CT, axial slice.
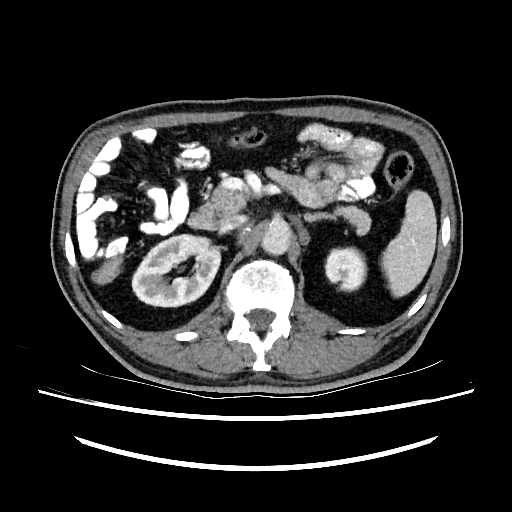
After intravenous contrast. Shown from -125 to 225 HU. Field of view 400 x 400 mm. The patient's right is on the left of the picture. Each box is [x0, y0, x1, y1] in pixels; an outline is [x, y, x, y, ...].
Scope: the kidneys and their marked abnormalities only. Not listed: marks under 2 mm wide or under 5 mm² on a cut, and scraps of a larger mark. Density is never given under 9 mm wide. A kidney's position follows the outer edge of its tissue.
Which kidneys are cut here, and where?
Right kidney tissue: outline [186, 233, 191, 234, 193, 236, 199, 236, 210, 239, 212, 242, 212, 246, 220, 250, 221, 264, 213, 283, 198, 298, 188, 304, 176, 308, 156, 308, 139, 301, 132, 290, 132, 279, 141, 260, 153, 247, 160, 244, 164, 240, 178, 234]; the slice crosses its interpolar region. Left kidney tissue: outline [342, 247, 355, 248, 361, 253, 365, 261, 366, 280, 362, 287, 357, 291, 346, 291, 339, 282, 330, 282, 326, 279, 326, 256, 330, 251]; the slice crosses its upper pole.
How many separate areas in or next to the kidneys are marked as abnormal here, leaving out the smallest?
None.
No abnormality is recorded in either kidney on this cut.